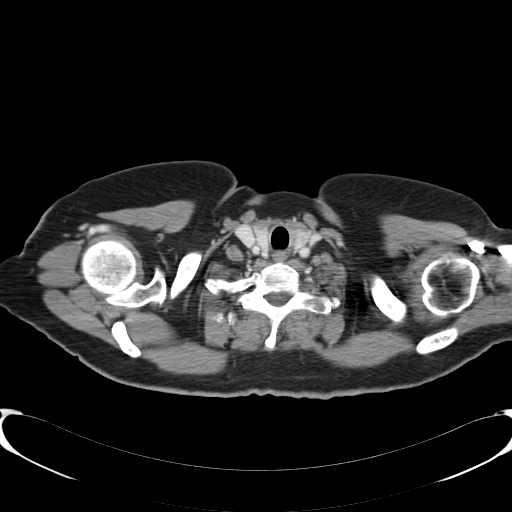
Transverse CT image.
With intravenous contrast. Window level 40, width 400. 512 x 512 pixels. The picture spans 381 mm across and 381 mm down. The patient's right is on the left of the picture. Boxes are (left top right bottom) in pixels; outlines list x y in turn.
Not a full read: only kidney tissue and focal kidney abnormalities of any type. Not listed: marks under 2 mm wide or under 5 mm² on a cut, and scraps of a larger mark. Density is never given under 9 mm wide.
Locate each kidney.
This slice is roughly 29 cm above the level of the kidneys and shows no kidney.
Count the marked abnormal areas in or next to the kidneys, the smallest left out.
None.